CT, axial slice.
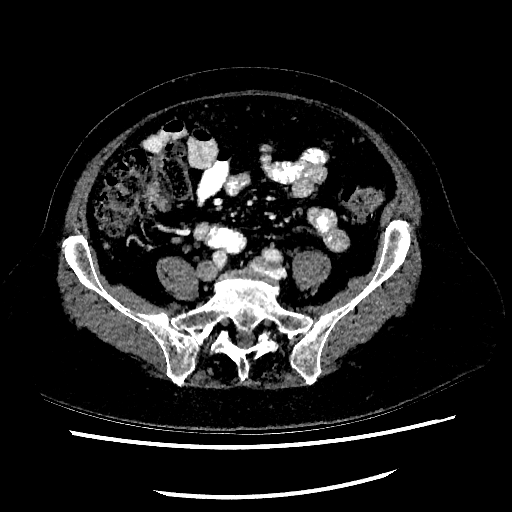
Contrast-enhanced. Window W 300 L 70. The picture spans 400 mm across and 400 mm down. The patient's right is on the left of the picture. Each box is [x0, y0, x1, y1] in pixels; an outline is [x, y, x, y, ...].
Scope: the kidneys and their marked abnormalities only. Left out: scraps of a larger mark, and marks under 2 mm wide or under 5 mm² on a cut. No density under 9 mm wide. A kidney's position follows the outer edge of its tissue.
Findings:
No kidney is on this slice, which lies about 3 cm below the level of the kidneys.